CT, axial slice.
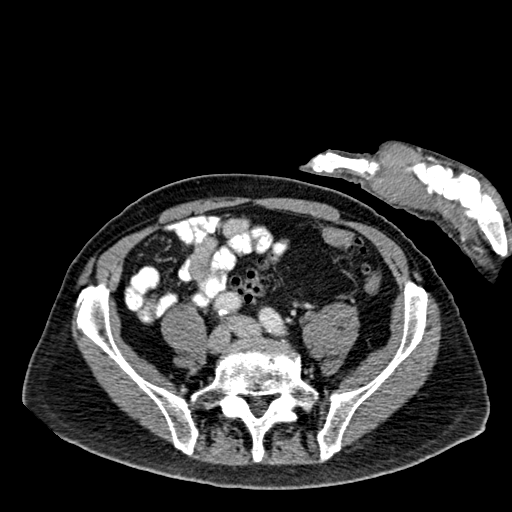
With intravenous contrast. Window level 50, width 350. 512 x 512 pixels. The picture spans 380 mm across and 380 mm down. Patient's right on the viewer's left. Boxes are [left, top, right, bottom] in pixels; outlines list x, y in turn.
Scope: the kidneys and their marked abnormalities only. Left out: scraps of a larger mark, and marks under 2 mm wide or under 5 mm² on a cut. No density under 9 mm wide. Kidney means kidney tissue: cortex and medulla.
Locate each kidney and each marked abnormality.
The slice lies below the level of the kidney, by about 4 cm; no kidney tissue is cut.